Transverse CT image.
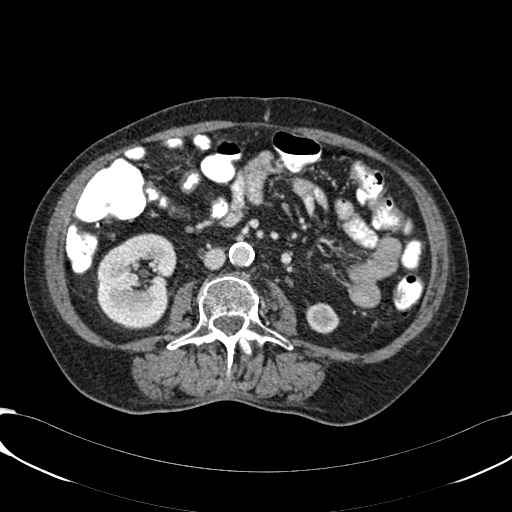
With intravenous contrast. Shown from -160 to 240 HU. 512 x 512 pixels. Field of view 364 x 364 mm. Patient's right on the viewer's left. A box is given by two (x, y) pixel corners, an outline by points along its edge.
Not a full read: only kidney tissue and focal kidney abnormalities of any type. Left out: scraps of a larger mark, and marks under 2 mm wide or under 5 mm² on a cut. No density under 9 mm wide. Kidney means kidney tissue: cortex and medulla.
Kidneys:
The right renal parenchyma is at (96, 232)-(177, 329), cut through its middle third. Left kidney (305, 301)-(341, 334), at the level of its lower third.
No lesion is recorded in either kidney on this cut.